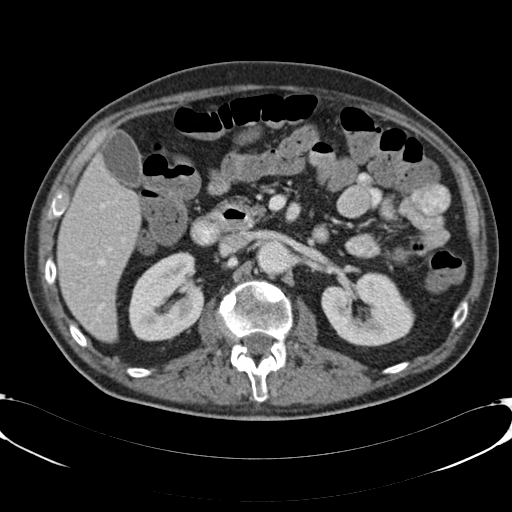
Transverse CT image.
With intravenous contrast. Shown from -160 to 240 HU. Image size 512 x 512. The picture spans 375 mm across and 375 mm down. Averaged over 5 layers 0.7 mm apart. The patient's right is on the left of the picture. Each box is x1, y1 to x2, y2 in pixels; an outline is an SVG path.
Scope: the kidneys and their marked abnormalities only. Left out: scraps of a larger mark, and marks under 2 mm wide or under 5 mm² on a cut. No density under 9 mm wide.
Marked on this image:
Right kidney tissue: outline M180 252L188 253L194 260V268L189 277L195 282L197 288L202 292L204 296L201 316H199L196 322L190 328L182 331L171 338L160 341L141 340L135 335L130 322V306L134 289L143 275L156 264L163 259Z. Left kidney tissue: outline M369 273L385 275L394 283L403 301L411 312L413 323L411 329L404 337L393 342L377 345H354L342 339L337 334L321 306V295L323 291L328 287H337L349 292L351 298L350 307L353 312V318L356 320L364 319L372 311L373 308L360 298L356 286L361 276Z.
The left kidney shows no marked focal abnormality here.